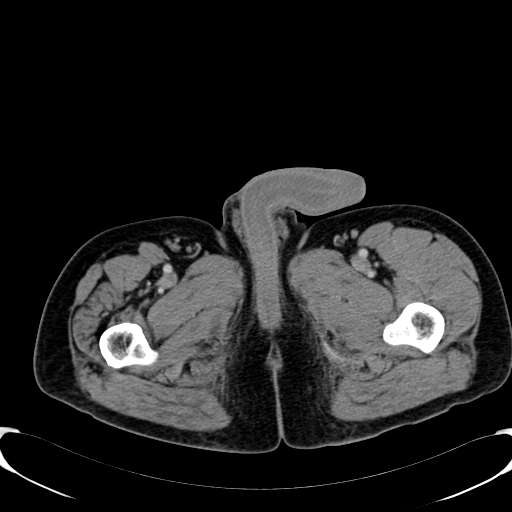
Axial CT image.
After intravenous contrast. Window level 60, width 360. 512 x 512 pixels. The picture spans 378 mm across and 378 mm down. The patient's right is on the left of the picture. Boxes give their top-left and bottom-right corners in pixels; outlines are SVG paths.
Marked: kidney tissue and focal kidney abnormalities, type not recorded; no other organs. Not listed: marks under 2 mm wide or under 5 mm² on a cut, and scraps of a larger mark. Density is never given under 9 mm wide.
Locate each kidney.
The slice lies below the level of the kidney, by roughly 21 cm; no kidney tissue is cut.
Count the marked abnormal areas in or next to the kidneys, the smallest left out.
None.